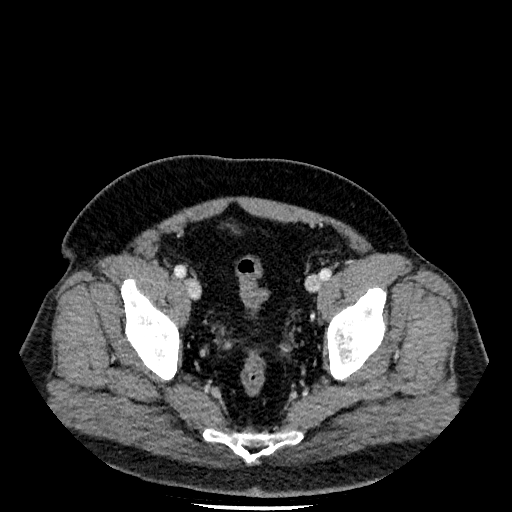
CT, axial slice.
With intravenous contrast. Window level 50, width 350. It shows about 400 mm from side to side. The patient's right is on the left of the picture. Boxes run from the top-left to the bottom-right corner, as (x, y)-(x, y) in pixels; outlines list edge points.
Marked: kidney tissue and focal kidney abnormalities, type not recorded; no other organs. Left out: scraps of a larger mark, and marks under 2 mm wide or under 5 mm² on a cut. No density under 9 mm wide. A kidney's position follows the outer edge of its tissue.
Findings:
This slice is about 12 cm below the level of the kidney and shows no kidney.